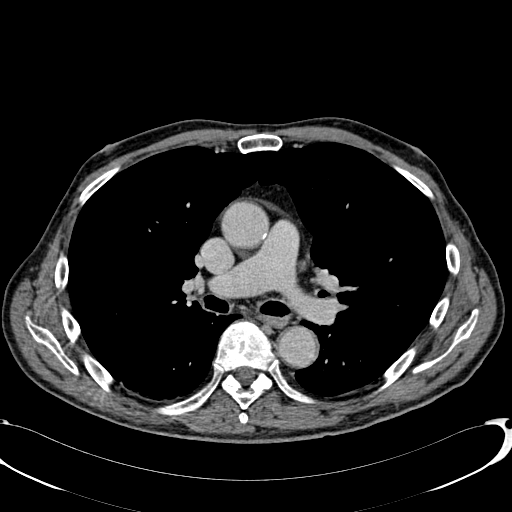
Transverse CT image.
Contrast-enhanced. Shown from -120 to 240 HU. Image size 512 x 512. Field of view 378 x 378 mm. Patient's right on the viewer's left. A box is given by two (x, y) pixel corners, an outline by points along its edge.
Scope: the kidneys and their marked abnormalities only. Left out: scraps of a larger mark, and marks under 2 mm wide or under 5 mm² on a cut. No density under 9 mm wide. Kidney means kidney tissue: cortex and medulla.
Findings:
The slice lies above the level of the kidneys, by about 18 cm; no kidney tissue is cut.